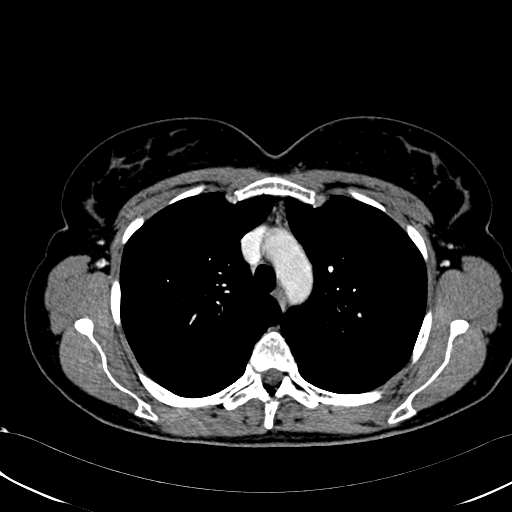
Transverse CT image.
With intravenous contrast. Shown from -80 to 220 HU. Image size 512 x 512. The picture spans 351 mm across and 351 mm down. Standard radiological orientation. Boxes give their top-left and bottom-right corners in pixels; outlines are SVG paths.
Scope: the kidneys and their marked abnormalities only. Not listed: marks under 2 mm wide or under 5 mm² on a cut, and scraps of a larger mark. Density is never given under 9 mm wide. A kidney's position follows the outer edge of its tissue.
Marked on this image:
The slice lies above the level of the kidneys, by about 17 cm; no kidney tissue is cut.